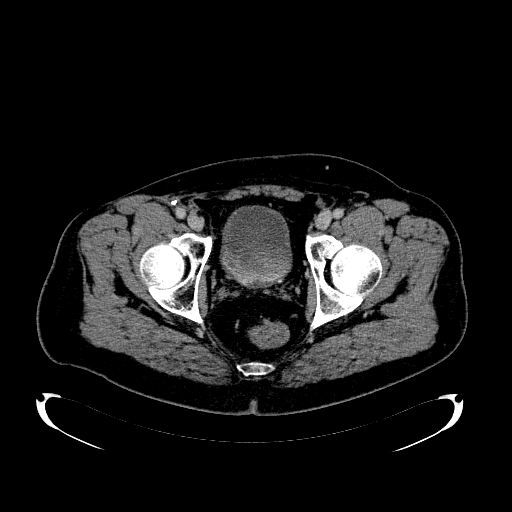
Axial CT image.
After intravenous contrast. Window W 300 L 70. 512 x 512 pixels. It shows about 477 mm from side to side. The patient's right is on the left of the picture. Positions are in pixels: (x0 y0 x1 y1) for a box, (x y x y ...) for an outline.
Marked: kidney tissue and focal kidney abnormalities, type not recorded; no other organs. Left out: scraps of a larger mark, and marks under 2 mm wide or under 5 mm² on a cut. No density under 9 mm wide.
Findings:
No kidney is on this slice, which lies roughly 19 cm below the level of the kidneys.